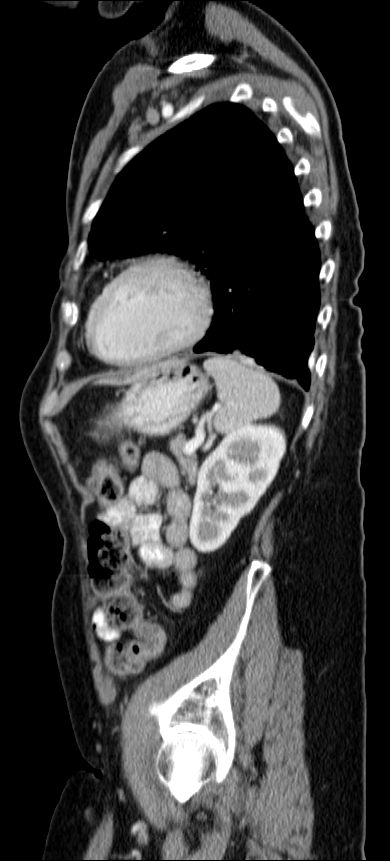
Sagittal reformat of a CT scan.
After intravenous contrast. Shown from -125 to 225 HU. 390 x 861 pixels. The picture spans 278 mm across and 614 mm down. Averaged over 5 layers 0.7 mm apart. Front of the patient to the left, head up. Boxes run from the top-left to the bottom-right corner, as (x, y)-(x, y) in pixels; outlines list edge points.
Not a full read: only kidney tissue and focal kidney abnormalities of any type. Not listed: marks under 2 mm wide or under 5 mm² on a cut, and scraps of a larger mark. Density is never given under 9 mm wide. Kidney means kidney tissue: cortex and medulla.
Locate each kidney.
The left renal parenchyma is at (187, 423)-(288, 554).
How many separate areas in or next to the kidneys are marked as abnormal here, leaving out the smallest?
None.
No focal abnormality is marked in the left kidney on this image.